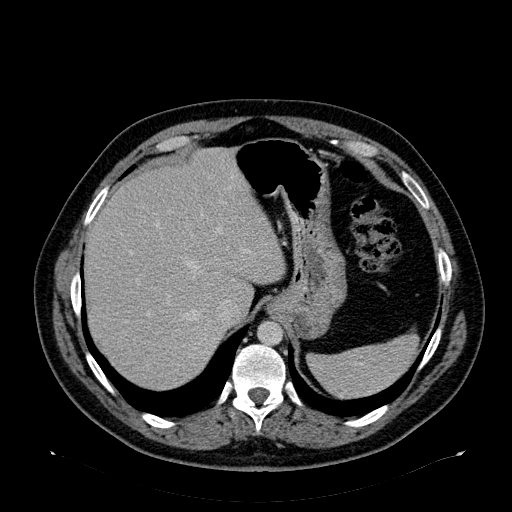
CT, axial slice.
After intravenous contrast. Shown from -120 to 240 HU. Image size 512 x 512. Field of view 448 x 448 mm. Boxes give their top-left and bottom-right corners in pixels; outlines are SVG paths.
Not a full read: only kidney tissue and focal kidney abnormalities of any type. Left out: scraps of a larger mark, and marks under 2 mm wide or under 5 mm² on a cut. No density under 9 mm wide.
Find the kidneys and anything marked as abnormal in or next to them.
No kidney is on this slice, which lies about 4 cm above the level of the kidneys.